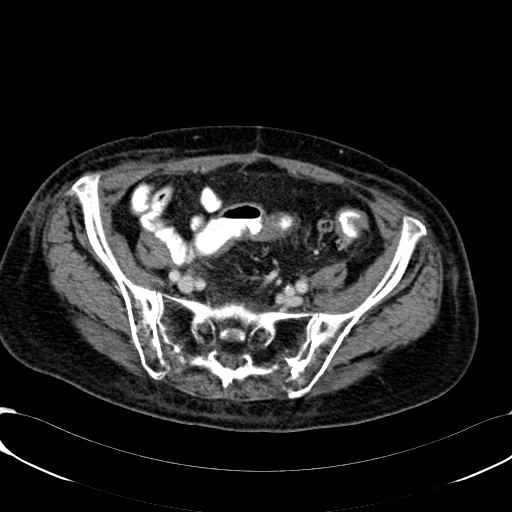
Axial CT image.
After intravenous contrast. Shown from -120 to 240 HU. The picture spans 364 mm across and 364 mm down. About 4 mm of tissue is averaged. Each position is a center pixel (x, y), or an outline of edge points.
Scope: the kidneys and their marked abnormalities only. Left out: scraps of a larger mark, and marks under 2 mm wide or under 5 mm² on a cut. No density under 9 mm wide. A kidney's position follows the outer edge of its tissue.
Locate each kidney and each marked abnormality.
The slice lies below the level of the kidneys, by about 7 cm; no kidney tissue is cut.